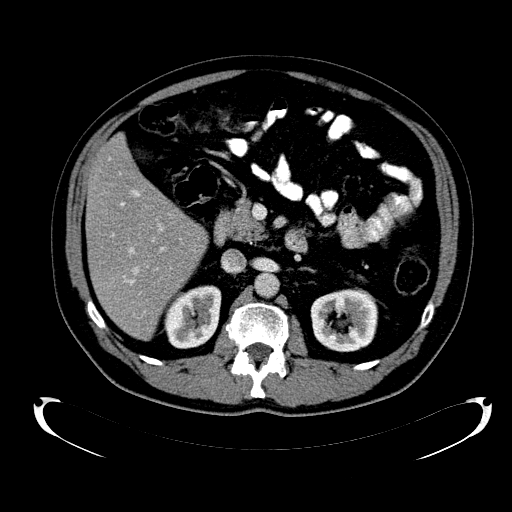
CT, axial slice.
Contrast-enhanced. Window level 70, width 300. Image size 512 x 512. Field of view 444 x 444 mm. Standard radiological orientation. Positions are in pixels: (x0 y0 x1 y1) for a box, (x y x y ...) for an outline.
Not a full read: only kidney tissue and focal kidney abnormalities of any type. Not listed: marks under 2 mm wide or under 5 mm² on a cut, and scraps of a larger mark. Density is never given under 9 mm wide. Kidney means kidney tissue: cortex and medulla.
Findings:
Right kidney (163 283 223 351), cut through its upper third. Left kidney tissue: (309 287 380 354).
No focal abnormality is marked in either kidney on this image.